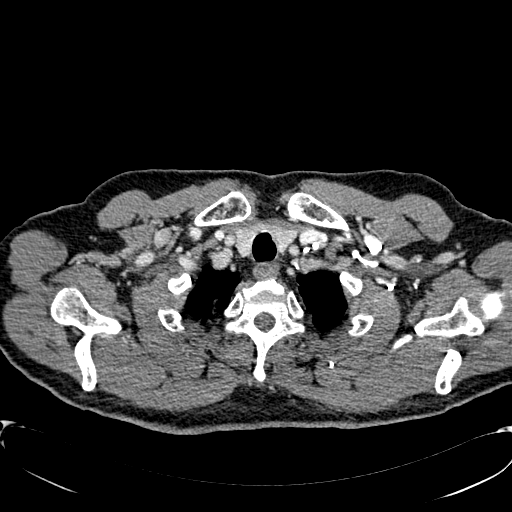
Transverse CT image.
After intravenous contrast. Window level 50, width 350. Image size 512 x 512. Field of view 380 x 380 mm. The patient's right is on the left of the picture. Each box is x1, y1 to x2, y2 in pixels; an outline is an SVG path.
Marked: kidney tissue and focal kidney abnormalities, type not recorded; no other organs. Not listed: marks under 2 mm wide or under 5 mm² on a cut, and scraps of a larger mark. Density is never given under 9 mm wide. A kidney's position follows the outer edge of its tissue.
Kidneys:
The slice lies above the level of the kidney, by about 25 cm; no kidney tissue is cut.